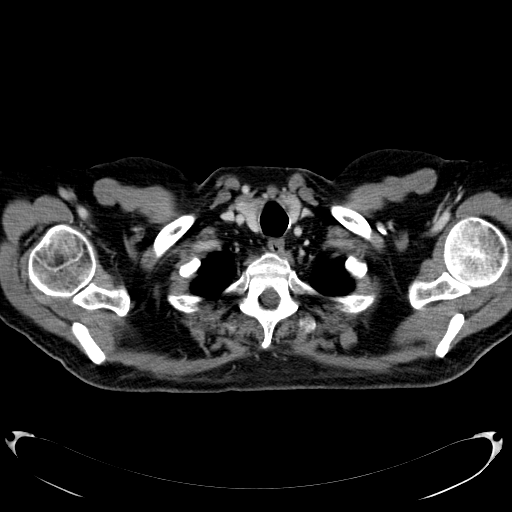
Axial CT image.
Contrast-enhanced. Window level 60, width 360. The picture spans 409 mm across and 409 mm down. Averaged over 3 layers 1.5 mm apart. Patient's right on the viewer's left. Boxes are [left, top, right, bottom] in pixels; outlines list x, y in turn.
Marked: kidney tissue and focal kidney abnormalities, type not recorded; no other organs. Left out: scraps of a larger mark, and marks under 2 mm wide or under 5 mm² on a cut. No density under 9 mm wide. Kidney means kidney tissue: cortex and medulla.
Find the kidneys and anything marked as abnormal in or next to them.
No kidney is on this slice, which lies about 24 cm above the level of the kidneys.